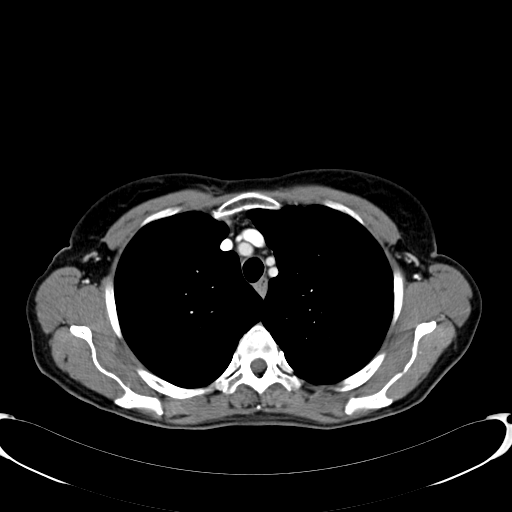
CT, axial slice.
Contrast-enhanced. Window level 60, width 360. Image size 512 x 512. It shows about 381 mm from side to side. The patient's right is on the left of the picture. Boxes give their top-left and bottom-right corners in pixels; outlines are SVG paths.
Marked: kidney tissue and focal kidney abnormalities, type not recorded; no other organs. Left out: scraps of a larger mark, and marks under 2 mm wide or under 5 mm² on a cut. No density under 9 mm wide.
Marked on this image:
No kidney is on this slice, which lies roughly 22 cm above the level of the kidneys.